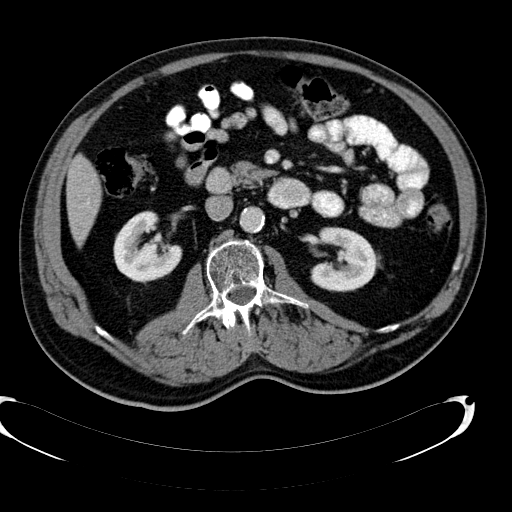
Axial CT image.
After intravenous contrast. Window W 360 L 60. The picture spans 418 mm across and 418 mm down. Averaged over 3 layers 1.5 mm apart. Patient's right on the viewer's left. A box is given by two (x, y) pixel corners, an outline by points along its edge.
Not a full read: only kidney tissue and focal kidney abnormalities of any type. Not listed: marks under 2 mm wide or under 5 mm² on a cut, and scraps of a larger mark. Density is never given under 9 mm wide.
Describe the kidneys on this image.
The right renal parenchyma is at (112, 210)-(183, 282), at the level of its interpolar region. Left kidney tissue: (309, 226)-(378, 294), at the level of its interpolar region.
No focal abnormality is marked in either kidney on this image.